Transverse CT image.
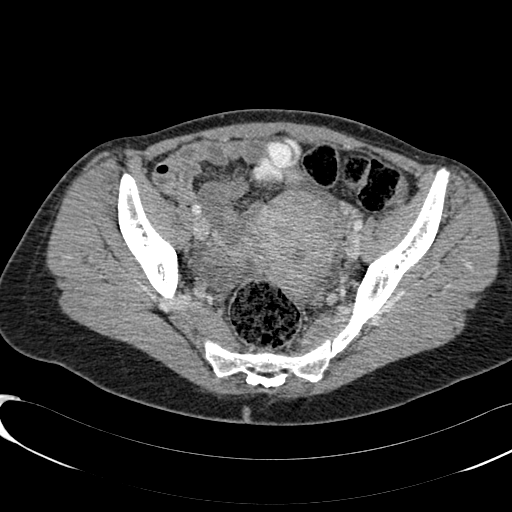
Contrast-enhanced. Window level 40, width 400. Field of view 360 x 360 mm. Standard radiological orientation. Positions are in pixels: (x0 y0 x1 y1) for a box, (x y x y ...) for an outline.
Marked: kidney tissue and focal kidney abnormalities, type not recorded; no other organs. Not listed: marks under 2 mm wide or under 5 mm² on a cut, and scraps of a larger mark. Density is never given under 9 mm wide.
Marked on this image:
No kidney is on this slice, which lies roughly 11 cm below the level of the kidneys.